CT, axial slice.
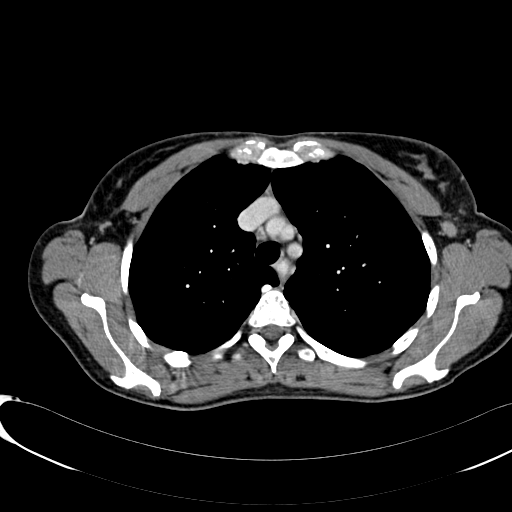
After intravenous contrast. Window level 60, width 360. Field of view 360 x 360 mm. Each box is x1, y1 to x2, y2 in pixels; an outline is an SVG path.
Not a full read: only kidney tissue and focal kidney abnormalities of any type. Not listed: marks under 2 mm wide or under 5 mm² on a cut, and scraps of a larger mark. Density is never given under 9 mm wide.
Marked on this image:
This slice is about 18 cm above the level of the kidneys and shows no kidney.